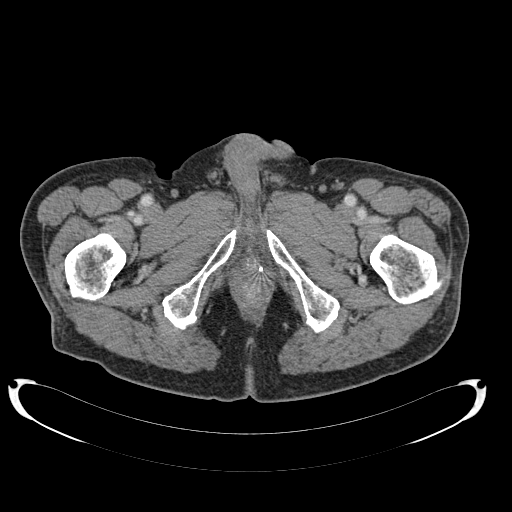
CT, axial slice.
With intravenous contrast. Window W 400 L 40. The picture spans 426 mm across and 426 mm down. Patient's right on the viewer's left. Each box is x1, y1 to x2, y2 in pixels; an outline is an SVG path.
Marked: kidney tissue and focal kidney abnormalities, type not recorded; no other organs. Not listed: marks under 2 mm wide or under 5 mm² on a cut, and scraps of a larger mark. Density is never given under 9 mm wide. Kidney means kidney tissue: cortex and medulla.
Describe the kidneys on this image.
The slice lies below the level of the kidneys, by about 21 cm; no kidney tissue is cut.